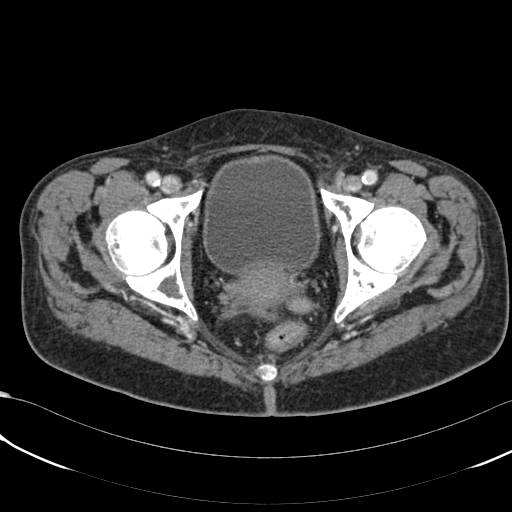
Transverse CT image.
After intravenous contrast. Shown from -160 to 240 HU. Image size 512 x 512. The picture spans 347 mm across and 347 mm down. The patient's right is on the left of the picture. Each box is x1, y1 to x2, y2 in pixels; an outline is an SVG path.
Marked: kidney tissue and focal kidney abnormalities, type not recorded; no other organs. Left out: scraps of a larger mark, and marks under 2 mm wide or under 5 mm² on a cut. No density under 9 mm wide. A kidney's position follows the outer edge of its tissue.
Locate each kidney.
No kidney is on this slice, which lies roughly 14 cm below the level of the kidneys.
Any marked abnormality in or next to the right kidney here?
No.
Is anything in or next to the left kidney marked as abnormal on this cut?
No.